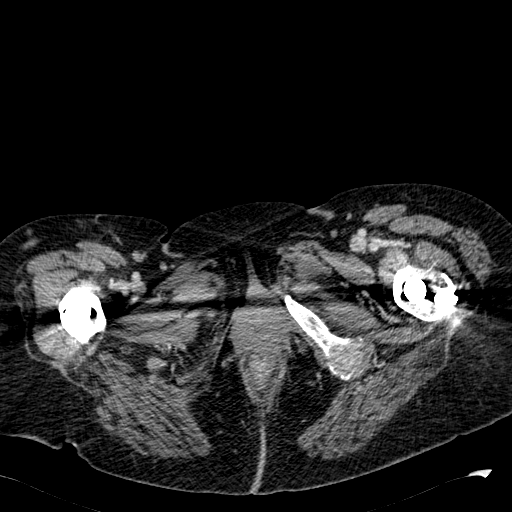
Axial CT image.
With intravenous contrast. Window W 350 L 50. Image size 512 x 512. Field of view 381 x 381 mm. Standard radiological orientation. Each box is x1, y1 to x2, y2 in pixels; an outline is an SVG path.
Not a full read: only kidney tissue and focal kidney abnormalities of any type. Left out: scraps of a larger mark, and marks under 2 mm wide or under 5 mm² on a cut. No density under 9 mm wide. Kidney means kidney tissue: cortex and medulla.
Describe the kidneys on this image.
The slice lies below the level of the kidneys, by roughly 20 cm; no kidney tissue is cut.